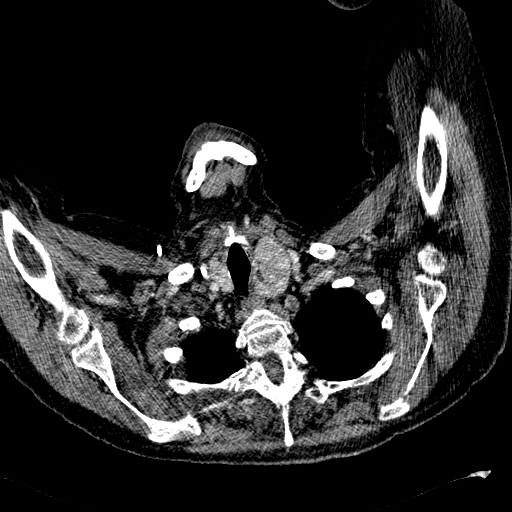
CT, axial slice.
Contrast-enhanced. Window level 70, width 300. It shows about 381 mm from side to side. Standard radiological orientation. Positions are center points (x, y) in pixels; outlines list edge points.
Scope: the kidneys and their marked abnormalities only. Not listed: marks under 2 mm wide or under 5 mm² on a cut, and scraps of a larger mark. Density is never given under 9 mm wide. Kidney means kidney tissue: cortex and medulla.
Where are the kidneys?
No kidney is on this slice, which lies about 20 cm above the level of the kidneys.
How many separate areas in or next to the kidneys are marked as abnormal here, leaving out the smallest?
None.